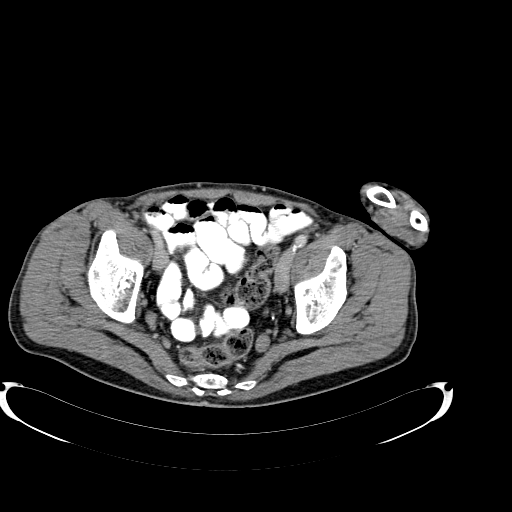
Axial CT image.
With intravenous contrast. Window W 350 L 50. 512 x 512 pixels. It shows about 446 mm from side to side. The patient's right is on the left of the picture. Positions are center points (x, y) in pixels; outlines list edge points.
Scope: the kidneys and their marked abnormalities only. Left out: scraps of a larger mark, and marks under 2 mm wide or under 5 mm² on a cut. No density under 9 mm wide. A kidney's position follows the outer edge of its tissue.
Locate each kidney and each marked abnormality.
The slice lies below the level of the kidneys, by roughly 12 cm; no kidney tissue is cut.